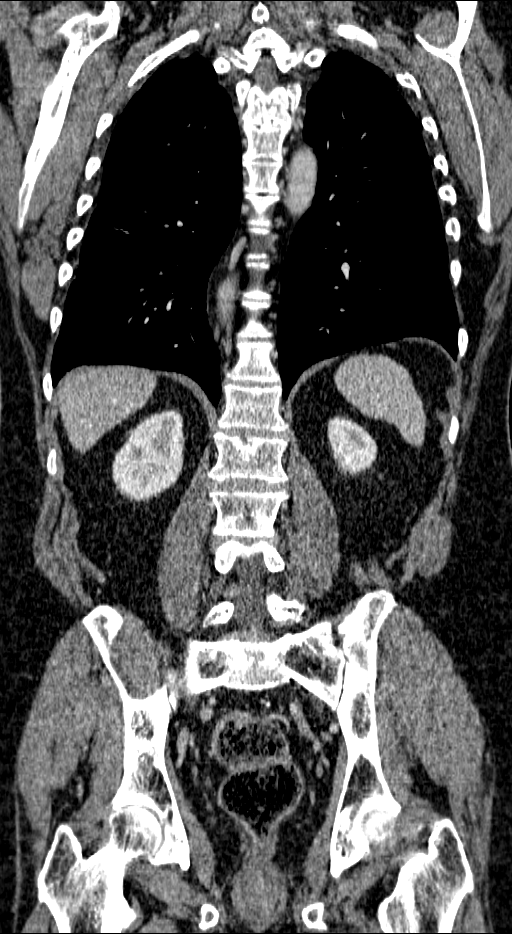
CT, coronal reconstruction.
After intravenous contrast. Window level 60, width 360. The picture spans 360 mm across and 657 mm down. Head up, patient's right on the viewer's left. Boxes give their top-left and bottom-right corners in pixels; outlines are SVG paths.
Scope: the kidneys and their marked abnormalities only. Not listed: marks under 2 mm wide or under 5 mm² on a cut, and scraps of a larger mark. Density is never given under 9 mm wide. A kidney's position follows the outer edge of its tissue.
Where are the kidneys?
Right kidney x1=110 y1=408 x2=185 y2=503. The left renal parenchyma is at x1=326 y1=414 x2=379 y2=478.
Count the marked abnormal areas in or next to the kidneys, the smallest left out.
None to list on this cut.
The left kidney shows no marked abnormality here.